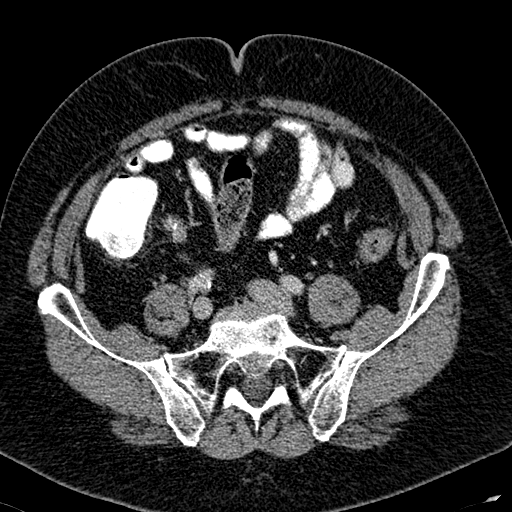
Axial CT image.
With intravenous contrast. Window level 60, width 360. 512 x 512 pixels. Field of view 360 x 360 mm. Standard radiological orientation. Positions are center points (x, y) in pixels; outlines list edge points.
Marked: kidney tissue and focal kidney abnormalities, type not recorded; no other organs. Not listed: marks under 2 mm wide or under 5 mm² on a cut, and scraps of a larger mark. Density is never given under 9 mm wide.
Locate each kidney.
This slice is roughly 7 cm below the level of the kidneys and shows no kidney.
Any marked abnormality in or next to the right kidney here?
No.
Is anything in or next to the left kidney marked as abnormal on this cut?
No.